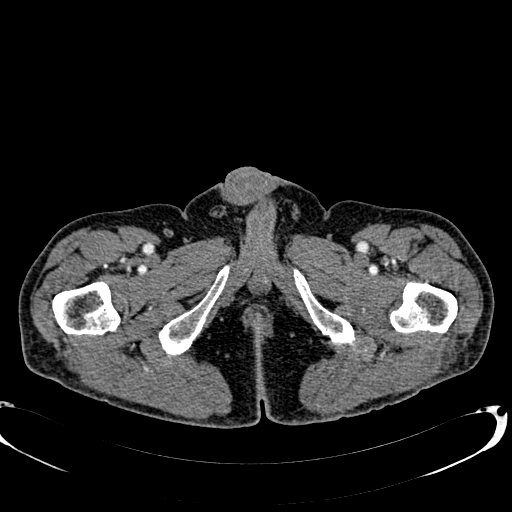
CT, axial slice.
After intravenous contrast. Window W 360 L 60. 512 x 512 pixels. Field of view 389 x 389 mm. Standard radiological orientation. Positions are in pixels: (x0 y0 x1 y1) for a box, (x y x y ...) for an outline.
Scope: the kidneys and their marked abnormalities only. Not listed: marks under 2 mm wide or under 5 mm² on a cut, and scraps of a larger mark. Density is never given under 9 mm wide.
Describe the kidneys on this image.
The slice lies below the level of the kidney, by about 23 cm; no kidney tissue is cut.